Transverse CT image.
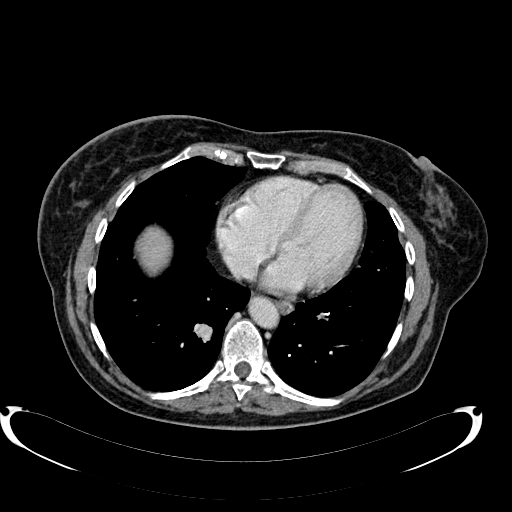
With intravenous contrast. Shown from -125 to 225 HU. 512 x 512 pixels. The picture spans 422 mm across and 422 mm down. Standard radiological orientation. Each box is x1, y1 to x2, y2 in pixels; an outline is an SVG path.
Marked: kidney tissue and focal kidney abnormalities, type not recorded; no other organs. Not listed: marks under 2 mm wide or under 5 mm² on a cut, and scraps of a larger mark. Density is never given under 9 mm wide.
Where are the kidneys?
No kidney is on this slice, which lies about 7 cm above the level of the kidneys.
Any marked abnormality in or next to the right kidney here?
No.
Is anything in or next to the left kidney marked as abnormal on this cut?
No.